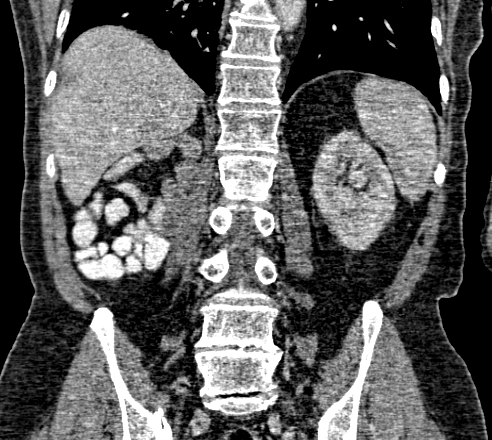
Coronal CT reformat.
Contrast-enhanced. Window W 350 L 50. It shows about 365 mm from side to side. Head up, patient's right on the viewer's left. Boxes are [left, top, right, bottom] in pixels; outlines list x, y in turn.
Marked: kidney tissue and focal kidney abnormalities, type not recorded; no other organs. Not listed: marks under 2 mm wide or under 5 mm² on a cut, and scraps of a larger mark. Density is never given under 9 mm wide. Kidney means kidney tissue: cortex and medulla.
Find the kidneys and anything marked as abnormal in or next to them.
No right kidney on this image. Left kidney tissue: [311, 129, 398, 252].